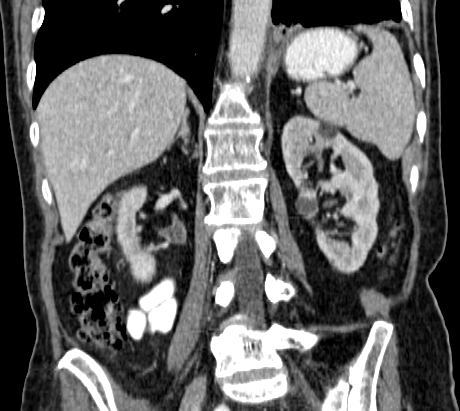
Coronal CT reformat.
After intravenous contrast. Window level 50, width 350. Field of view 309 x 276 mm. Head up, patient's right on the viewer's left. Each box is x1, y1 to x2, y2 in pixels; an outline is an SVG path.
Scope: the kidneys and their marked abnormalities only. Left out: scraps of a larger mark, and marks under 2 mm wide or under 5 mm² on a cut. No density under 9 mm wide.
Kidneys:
Right kidney x1=115 y1=185 x2=157 y2=281. Left kidney tissue: outline M296 116L319 118L320 125L318 132L321 137L325 140H331L335 137L337 132H340L348 141L361 150L370 161L371 166L373 168V173L379 187L380 207L378 209V214L376 218L377 237L371 249L368 252L367 258L362 266L356 272L350 275L339 272L334 268L333 263L324 255L316 240V228H322L338 241H347L350 243L352 240V232L355 228V225L351 219H346L344 217L343 198L338 190L328 192L323 187L325 183H328L331 180L335 172H341L345 168L343 167L342 160L334 158L332 150H321L317 147H312L306 158L303 160V165L301 167V183L300 185H296L287 172V169L285 167L284 156L282 153V135L284 132V127L290 118H294Z.
Abnormality of the left kidney, medial interpolar region, 16 mm, at x1=294 y1=195 x2=319 y2=220; mean about 10 HU, close to water in density, lower than the kidney tissue beside it (about 95 HU). The left kidney has an abnormality of 14 mm, upper pole, at x1=317 y1=121 x2=340 y2=142; attenuation near 0 HU, hypodense to the adjacent parenchyma (100 HU).